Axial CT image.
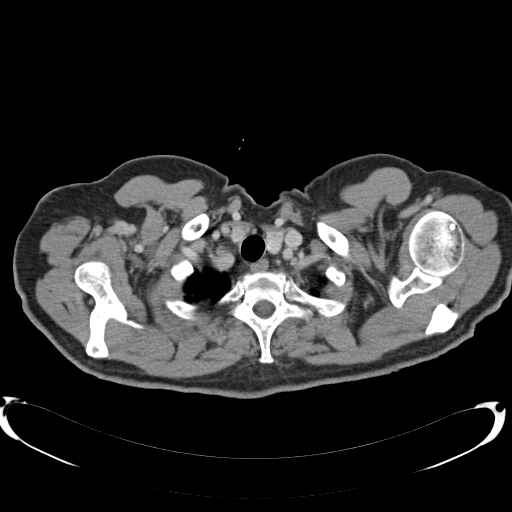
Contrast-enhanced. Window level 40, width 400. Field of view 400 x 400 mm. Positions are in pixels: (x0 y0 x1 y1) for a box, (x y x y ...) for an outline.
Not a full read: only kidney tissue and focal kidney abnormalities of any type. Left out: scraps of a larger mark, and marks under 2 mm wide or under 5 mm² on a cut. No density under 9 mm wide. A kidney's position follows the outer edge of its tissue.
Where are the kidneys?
This slice is roughly 23 cm above the level of the kidneys and shows no kidney.
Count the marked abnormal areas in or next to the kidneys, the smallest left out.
None.